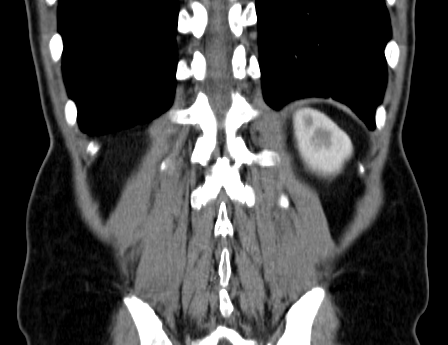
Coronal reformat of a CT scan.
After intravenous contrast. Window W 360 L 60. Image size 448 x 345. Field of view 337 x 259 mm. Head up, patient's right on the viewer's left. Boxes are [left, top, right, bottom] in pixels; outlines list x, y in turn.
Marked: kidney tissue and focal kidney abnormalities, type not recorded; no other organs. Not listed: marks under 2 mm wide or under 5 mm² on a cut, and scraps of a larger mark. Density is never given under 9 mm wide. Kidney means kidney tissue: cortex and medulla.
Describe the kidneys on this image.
The right kidney is not seen on this cut. The left renal parenchyma is at [293, 105, 354, 177].
The left kidney shows no marked focal lesion here.